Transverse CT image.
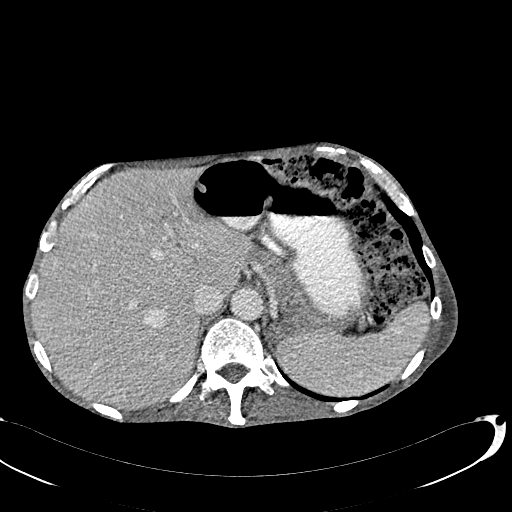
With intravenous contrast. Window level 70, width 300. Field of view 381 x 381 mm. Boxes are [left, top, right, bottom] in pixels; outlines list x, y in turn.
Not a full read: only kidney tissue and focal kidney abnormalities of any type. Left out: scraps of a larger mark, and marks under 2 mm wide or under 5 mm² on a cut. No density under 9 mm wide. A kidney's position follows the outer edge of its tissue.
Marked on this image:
The slice lies above the level of the kidney, by roughly 6 cm; no kidney tissue is cut.